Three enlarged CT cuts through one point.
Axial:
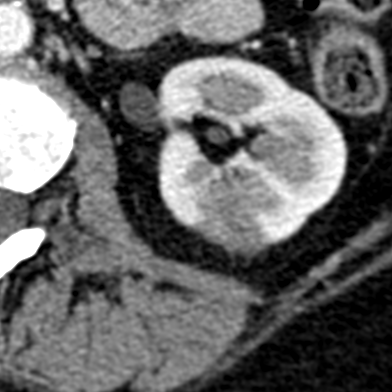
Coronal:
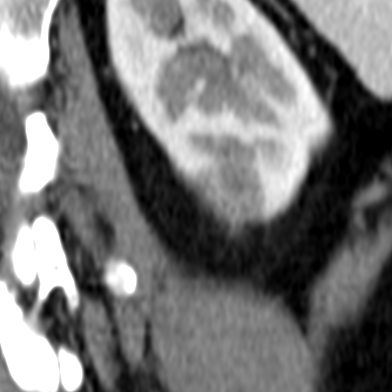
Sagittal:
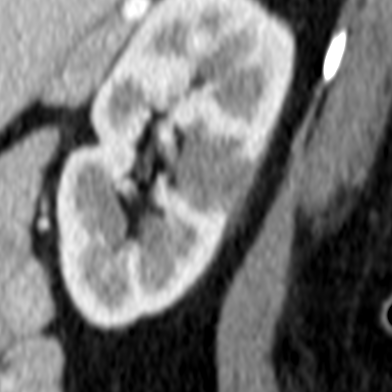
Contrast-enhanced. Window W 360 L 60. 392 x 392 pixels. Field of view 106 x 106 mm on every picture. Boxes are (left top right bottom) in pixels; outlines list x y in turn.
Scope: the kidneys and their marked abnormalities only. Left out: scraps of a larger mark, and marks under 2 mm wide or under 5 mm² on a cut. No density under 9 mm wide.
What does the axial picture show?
Left kidney tissue: outline (199 58 248 58 250 59 248 62 271 70 289 86 319 104 338 123 341 133 345 135 345 146 347 148 345 177 336 198 329 205 317 210 290 237 272 247 265 248 263 246 265 233 260 230 258 223 244 212 209 210 201 216 193 228 189 228 175 221 164 207 164 201 159 193 161 146 171 132 189 132 198 139 201 153 209 161 204 163 209 171 231 173 234 169 229 162 235 158 235 155 253 155 257 161 260 158 260 133 256 128 249 129 238 125 229 125 200 111 188 118 174 118 166 113 161 102 161 84 164 77 178 65 192 63).
- 20 x 11 mm focal abnormality of the left kidney, posterior part, at (192 208 267 256); attenuation near 65 HU, hypodense to the adjacent parenchyma (115 HU).
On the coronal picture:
Left kidney tissue: outline (107 0 246 0 269 21 316 92 330 120 331 129 331 134 312 153 308 167 294 196 287 205 269 216 258 216 262 198 261 188 257 183 258 177 255 171 251 168 236 166 225 159 218 159 208 167 201 169 198 176 193 180 187 179 180 172 168 151 152 133 129 99 124 82 113 66) (partly outside the picture).
- 19 x 16 mm focal abnormality of the left kidney, at (194 157 264 223).
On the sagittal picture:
Left kidney tissue: outline (159 0 253 1 271 15 282 19 294 36 295 53 292 74 280 111 260 155 234 158 229 167 217 169 211 177 210 188 205 193 210 209 213 212 226 213 227 218 212 256 201 275 173 305 163 311 142 313 123 329 103 329 79 315 74 304 75 299 67 288 60 267 56 227 58 183 63 166 71 155 98 143 91 119 96 93 107 81 145 18).
- Focal abnormality of the left kidney, posterior mid portion, 19 x 12 mm, at (202 155 262 226).
The focal abnormality at (192 208 267 256) (axial), (194 157 264 223) (coronal) and (202 155 262 226) (sagittal) is one and the same: left kidney, posterior mid portion, 19 mm wide, 15 mm deep and 18 mm tall on these cuts.